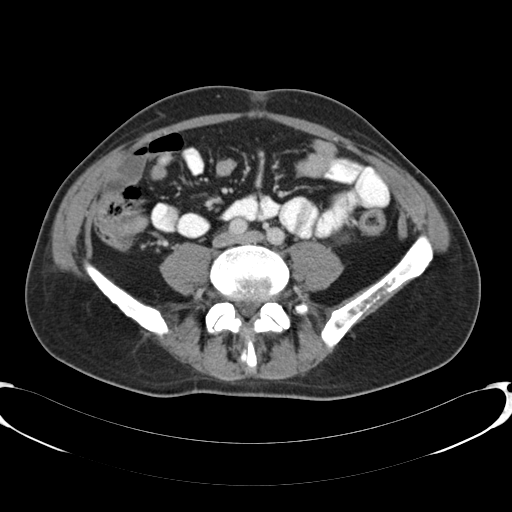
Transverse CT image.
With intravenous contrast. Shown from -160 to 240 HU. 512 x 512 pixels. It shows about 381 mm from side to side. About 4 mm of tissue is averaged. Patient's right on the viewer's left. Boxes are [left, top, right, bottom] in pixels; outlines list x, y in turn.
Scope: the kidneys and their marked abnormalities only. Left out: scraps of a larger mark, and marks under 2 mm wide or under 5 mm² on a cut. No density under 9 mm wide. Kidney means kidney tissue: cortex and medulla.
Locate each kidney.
No kidney is on this slice, which lies roughly 4 cm below the level of the kidneys.
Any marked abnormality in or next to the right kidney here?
No.
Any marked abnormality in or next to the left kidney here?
No.